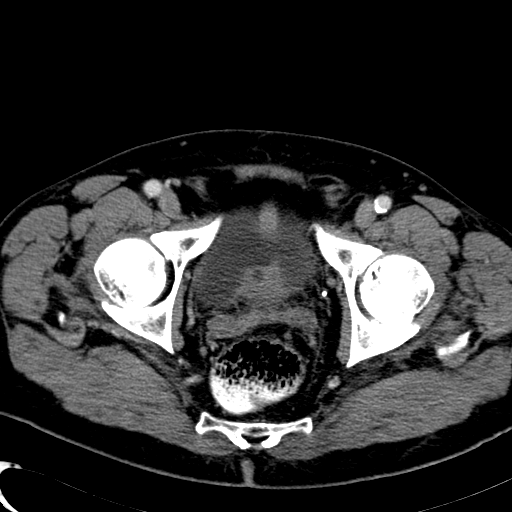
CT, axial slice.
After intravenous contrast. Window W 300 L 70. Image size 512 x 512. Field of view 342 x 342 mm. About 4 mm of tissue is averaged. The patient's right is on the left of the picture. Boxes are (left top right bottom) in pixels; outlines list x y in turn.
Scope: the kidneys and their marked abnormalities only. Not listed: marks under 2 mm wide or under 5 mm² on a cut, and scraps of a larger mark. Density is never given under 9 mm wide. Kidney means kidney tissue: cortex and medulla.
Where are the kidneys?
The slice lies below the level of the kidneys, by about 14 cm; no kidney tissue is cut.
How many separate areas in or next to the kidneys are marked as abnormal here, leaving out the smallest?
None.